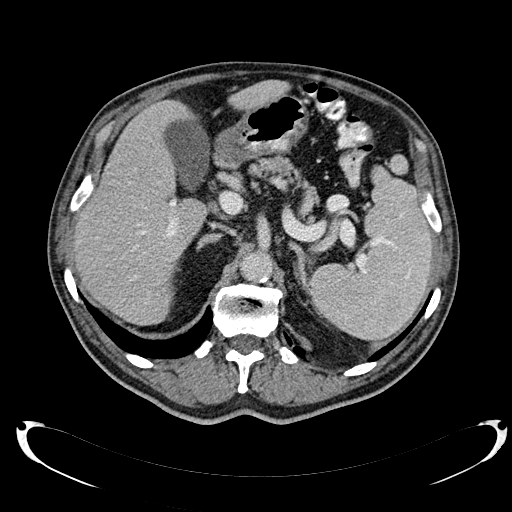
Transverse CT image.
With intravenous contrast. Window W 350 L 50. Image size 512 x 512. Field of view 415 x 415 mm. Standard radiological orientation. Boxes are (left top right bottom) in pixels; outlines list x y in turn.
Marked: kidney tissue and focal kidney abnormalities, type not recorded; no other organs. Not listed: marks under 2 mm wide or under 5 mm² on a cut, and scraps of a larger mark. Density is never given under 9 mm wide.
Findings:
The slice lies above the level of the kidneys, by less than 3 cm; no kidney tissue is cut.